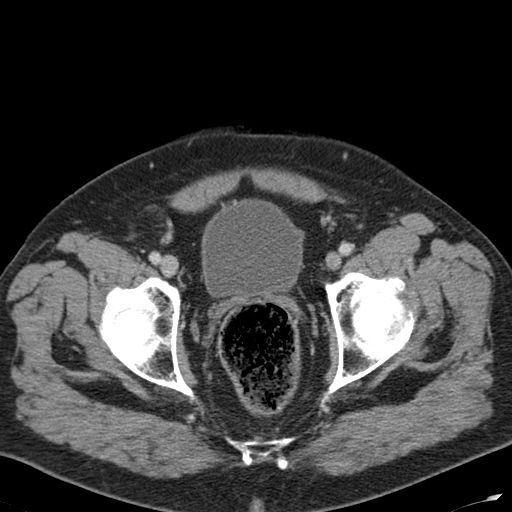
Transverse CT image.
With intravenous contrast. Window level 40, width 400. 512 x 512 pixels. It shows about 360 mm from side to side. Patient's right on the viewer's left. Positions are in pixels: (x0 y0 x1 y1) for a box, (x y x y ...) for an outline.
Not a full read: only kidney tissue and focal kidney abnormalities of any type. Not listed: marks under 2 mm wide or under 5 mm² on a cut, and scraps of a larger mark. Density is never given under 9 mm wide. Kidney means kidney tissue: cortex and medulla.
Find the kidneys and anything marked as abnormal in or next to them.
This slice is roughly 17 cm below the level of the kidneys and shows no kidney.